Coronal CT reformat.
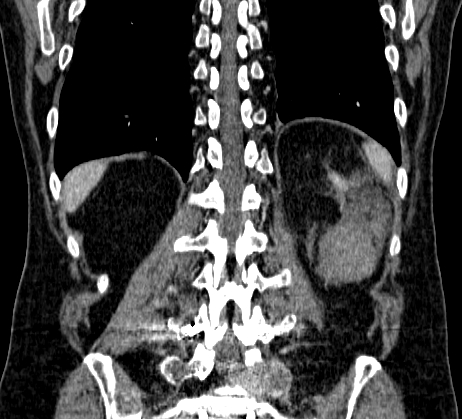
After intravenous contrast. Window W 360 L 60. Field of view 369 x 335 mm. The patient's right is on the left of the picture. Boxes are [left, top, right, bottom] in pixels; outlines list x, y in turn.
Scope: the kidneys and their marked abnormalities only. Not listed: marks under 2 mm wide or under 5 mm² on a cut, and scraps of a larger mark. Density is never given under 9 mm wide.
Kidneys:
No right kidney on this image. Left kidney tissue: outline [349, 181, 353, 185, 352, 187, 352, 194, 351, 195, 352, 197, 351, 198, 356, 199, 357, 203, 349, 203, 347, 205, 344, 205, 343, 203, 344, 202, 343, 186].
| Finding | Site and notes | Size | Density | Location |
|---|---|---|---|---|
| lesion, left kidney | - | 90 x 50 mm | - | outline [353, 177, 374, 177, 370, 182, 370, 184, 363, 184, 362, 185, 365, 188, 379, 188, 382, 194, 387, 199, 390, 214, 389, 225, 387, 226, 388, 236, 382, 240, 376, 240, 372, 241, 375, 242, 378, 254, 376, 267, 369, 274, 355, 282, 337, 284, 329, 280, 326, 276, 319, 274, 318, 265, 322, 263, 320, 240, 336, 226, 341, 215, 342, 205, 346, 205, 348, 203, 361, 202, 360, 201, 351, 199, 353, 197, 351, 195, 353, 186, 350, 181, 354, 179] |